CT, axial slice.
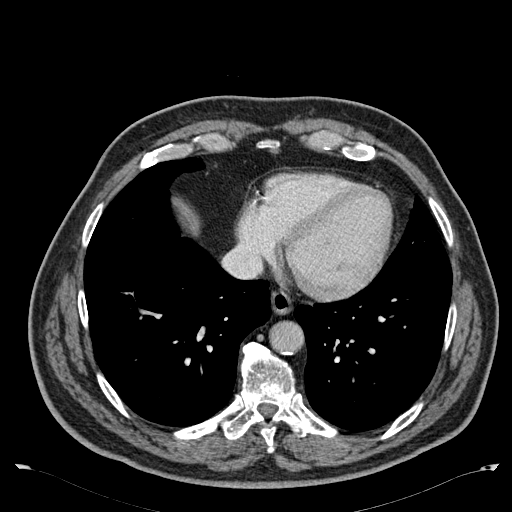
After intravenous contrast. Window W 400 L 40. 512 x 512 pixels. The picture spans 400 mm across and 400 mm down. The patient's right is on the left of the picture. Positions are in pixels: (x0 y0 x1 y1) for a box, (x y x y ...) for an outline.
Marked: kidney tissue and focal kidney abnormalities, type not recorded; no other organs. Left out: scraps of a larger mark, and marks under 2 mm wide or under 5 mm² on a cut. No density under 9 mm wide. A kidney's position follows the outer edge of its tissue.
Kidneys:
This slice is about 7 cm above the level of the kidneys and shows no kidney.